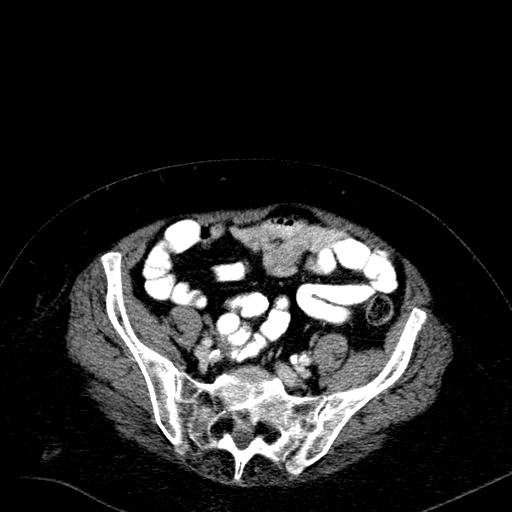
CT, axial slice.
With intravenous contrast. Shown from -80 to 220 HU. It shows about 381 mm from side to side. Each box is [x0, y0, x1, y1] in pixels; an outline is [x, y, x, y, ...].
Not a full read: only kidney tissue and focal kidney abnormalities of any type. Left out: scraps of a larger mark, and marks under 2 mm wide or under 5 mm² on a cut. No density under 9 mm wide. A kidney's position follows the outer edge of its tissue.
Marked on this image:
No kidney is on this slice, which lies roughly 8 cm below the level of the kidneys.